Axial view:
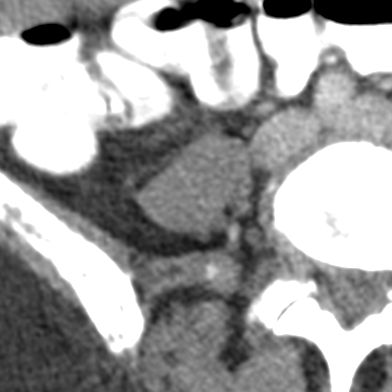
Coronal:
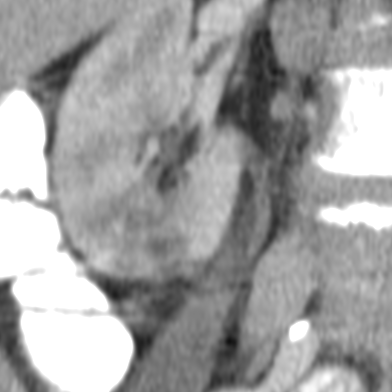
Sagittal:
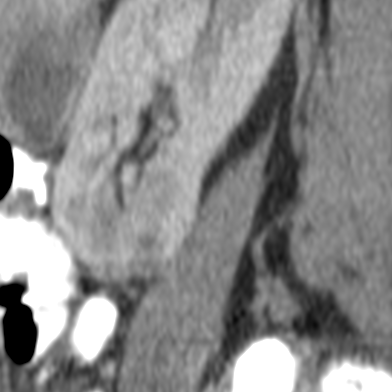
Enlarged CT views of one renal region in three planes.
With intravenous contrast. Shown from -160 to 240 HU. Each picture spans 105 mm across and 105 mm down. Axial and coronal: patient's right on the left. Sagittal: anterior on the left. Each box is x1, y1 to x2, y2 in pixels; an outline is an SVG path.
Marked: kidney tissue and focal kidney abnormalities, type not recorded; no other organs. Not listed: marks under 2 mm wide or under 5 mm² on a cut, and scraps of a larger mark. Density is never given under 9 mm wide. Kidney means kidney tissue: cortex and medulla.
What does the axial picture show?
On the right, this cut meets only the focal abnormality; it joins the kidney tissue on other slices.
10 x 3 mm focal abnormality of the right kidney, outline M177 123H192L194 125L198 126L204 134H165L171 126H174Z.
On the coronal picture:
Right kidney x1=50 y1=0 x2=242 y2=283.
9 x 7 mm focal abnormality of the right kidney, lower pole, outline M157 238H175L177 239L183 250L181 258L171 262H160L154 259L151 249V244L153 240Z.
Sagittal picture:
Right kidney tissue: x1=50 y1=0 x2=296 y2=286 (cut off by the picture's edge).
Right renal focal abnormality, at x1=137 y1=237 x2=158 y2=257; seen only at its margin on this cut.